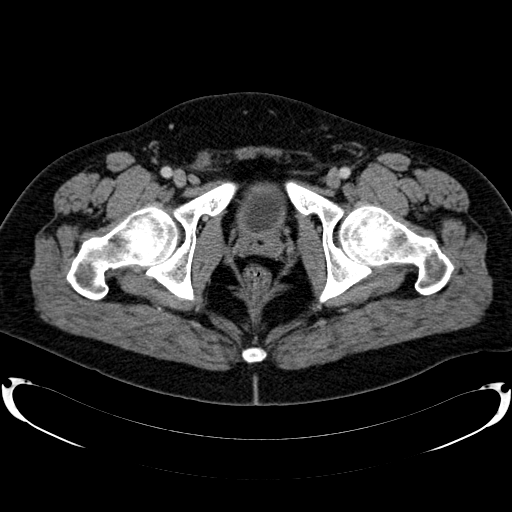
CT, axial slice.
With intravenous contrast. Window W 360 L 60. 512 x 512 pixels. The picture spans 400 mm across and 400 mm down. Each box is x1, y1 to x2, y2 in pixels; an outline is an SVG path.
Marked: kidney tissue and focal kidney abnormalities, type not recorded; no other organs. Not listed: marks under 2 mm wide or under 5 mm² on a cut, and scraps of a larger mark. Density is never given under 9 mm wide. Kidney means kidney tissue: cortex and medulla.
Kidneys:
The slice lies below the level of the kidneys, by about 20 cm; no kidney tissue is cut.